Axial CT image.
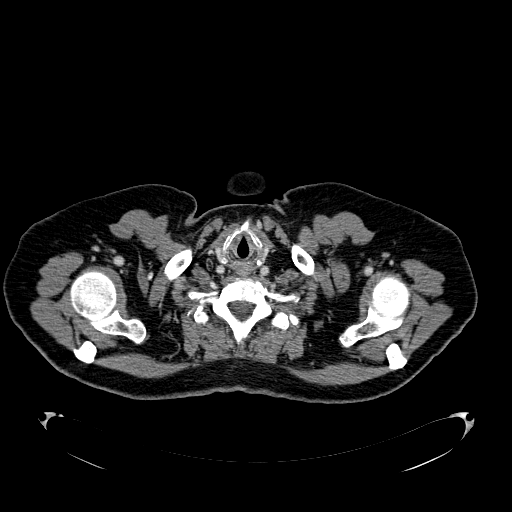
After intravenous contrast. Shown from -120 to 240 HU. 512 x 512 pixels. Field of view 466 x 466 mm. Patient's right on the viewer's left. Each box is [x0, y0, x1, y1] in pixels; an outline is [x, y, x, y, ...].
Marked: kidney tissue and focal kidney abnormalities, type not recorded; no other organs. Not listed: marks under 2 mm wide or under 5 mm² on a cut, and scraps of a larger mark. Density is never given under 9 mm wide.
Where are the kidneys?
The slice lies above the level of the kidneys, by roughly 31 cm; no kidney tissue is cut.
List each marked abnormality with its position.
None.